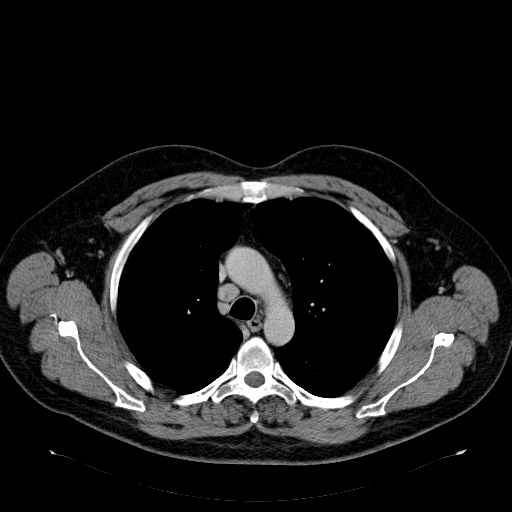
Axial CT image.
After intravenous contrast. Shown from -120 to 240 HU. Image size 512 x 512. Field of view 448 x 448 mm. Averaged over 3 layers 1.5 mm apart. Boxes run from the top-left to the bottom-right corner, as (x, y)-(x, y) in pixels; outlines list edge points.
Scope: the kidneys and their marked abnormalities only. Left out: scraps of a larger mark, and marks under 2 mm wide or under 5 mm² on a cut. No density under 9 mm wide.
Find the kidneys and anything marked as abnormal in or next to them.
No kidney is on this slice, which lies roughly 21 cm above the level of the kidneys.